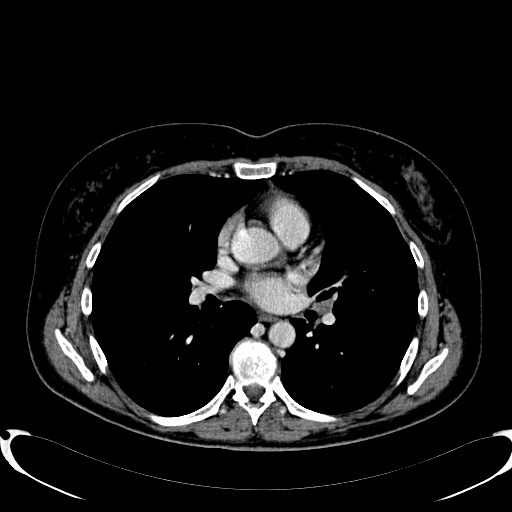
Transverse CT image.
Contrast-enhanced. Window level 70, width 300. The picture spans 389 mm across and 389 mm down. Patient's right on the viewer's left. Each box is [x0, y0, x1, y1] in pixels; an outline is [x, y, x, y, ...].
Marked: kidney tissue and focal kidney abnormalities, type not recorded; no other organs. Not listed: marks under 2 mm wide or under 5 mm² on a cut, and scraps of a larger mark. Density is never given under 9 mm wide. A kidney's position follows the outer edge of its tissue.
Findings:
The slice lies above the level of the kidneys, by about 12 cm; no kidney tissue is cut.